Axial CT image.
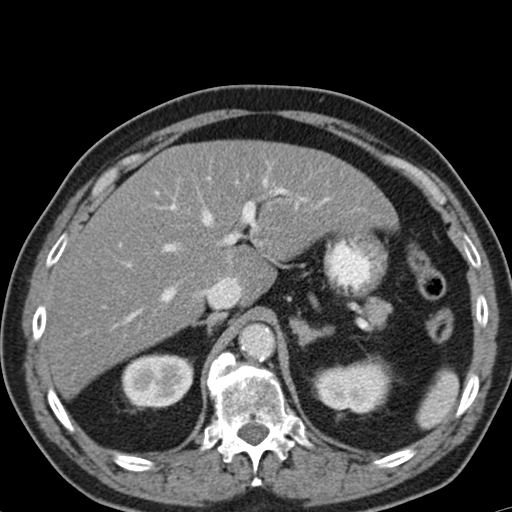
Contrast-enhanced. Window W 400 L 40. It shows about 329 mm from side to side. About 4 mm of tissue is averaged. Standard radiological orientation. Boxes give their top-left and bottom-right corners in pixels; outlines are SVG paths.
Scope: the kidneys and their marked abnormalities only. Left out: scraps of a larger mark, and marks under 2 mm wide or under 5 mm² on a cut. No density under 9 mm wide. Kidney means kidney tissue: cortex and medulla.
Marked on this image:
Right kidney x1=120 y1=354 x2=194 y2=409; the slice crosses its upper third. The left renal parenchyma is at x1=318 y1=363 x2=387 y2=415; the slice crosses its upper third.
No focal abnormality is marked in the right kidney on this image.